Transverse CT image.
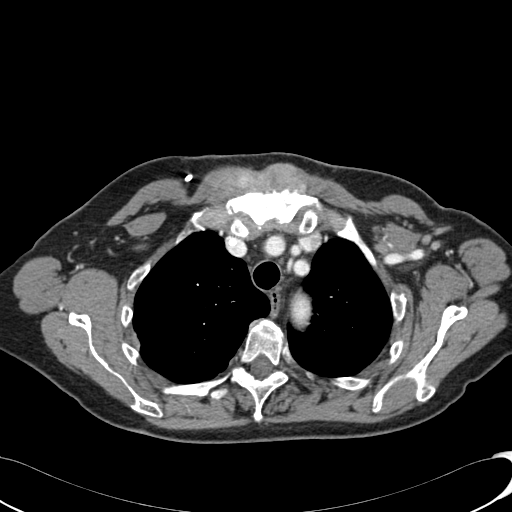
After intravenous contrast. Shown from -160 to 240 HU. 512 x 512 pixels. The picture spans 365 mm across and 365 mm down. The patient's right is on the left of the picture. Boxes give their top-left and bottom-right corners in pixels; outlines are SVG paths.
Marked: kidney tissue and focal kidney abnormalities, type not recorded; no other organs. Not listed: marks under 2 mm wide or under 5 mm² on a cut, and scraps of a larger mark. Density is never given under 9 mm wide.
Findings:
This slice is roughly 19 cm above the level of the kidneys and shows no kidney.